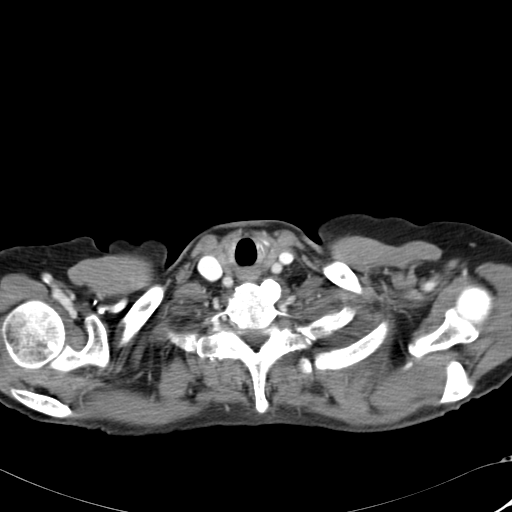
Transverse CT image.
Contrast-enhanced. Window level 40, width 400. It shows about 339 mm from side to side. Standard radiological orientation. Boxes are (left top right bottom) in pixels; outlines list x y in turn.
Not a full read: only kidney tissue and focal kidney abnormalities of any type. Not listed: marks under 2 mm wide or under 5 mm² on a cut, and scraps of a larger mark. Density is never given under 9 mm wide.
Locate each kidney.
No kidney is on this slice, which lies about 27 cm above the level of the kidney.
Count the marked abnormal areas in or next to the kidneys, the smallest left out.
None.